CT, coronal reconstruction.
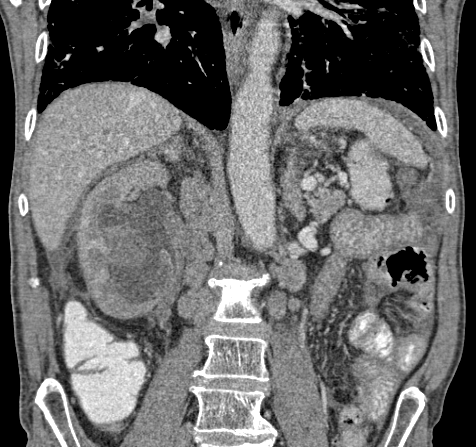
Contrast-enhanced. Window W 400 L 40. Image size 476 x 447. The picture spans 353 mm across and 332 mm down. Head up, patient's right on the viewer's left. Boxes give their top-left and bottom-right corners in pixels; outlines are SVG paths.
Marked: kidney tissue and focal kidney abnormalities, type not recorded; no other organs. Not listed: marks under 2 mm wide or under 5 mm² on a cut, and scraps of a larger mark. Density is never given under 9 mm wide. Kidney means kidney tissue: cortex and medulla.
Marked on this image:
Right kidney tissue: outline M147 161L158 163L161 166L162 172L168 180V183L165 186H152L145 183L135 185L128 196L123 208L115 218L102 223L89 224L87 226V233L91 238L101 239L105 241L107 252L104 259L106 261L113 262L109 266L108 273L103 279L104 289L106 291L114 292L123 301L128 302L132 305H138L144 301H147L150 298L158 299L153 309L145 316L116 319L106 314L97 305L92 293L85 283L83 267L79 259L80 254L78 252V244L76 241V222L79 218L84 200L95 185L106 176L118 169L125 168L128 165Z. The left kidney is not seen on this cut.
[{"finding": "focal lesion", "kidney": "right", "size": "53 by 29 mm", "density": "mean about 35 HU", "location": "outline M88 224L127 225L142 234L151 259L148 261L133 264L115 263L107 260L105 258L107 251L105 242L102 240L91 239L87 235Z"},
{"finding": "focal lesion", "kidney": "right", "size": "35 by 24 mm", "density": "average density 40 HU, close to the kidney tissue beside it (about 35 HU)", "location": "outline M170 219L181 220L184 223V226L193 234L192 238L179 251L180 258L175 266L158 253L159 249L170 245V240L172 235L164 225Z"}]